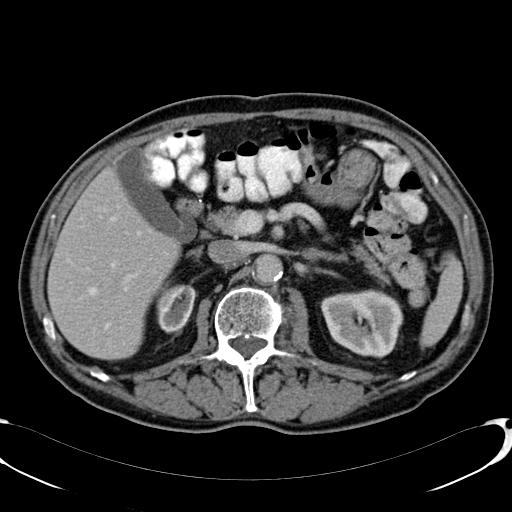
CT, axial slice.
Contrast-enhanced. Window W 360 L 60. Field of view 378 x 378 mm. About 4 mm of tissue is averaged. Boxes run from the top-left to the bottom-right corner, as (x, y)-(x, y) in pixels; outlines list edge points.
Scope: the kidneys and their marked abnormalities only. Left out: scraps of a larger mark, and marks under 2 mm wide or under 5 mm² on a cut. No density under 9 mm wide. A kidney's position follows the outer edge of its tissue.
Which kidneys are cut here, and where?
The right renal parenchyma is at (155, 284)-(198, 334), cut through its upper third. Left kidney tissue: (319, 288)-(404, 360), cut through its upper third.
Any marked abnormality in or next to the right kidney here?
No. No focal abnormality is marked in the right kidney on this image.
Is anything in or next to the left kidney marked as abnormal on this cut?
No. No focal abnormality is marked in the left kidney on this image.